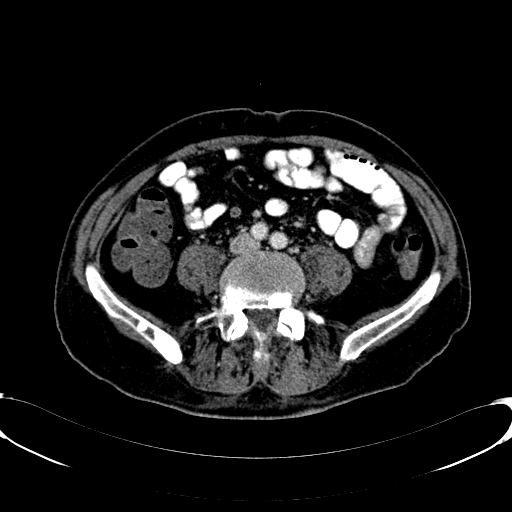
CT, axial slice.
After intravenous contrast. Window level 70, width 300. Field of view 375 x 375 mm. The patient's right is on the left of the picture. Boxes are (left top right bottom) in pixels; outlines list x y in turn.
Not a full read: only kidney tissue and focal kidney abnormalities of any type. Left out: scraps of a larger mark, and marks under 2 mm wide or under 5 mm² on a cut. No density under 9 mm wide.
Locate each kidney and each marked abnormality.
The slice lies below the level of the kidneys, by about 4 cm; no kidney tissue is cut.